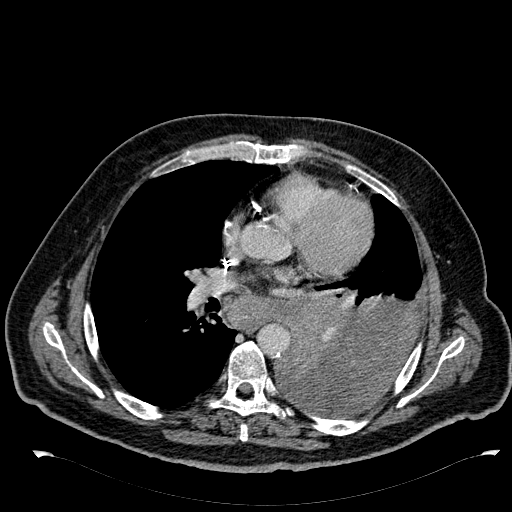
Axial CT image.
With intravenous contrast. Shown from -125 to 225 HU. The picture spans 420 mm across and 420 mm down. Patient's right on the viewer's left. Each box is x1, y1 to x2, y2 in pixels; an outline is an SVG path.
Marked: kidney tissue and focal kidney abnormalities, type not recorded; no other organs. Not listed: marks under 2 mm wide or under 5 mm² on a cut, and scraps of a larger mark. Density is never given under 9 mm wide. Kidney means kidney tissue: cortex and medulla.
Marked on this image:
No kidney is on this slice, which lies roughly 15 cm above the level of the kidneys.